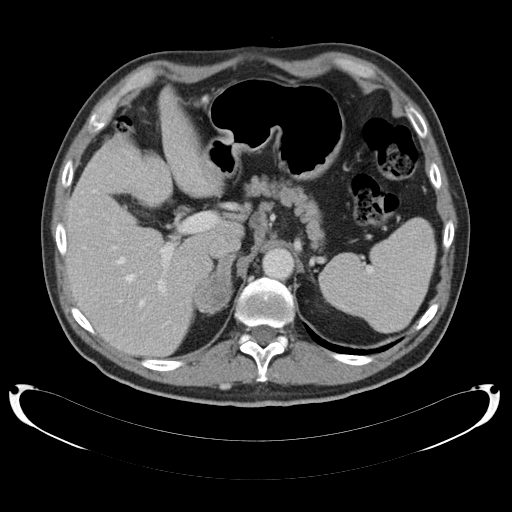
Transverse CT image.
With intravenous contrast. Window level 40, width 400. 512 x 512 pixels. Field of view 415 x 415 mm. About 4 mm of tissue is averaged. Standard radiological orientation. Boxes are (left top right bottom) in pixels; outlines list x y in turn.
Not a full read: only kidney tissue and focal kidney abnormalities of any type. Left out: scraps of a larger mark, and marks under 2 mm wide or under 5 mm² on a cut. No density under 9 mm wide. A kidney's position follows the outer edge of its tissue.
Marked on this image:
This slice is less than 3 cm above the level of the kidneys and shows no kidney.